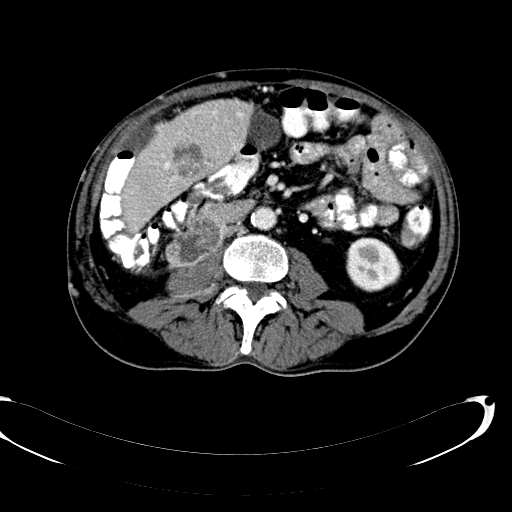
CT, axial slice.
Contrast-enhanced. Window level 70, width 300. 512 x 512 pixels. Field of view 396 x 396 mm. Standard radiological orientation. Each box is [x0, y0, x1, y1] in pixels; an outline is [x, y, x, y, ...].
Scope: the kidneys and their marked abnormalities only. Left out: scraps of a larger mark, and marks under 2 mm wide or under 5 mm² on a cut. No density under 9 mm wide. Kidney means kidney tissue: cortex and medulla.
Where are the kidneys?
The right kidney is not seen on this cut. The left renal parenchyma is at [345, 236, 403, 293], at the level of its lower third.
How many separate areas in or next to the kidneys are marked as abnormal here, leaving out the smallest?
None.
The left kidney shows no marked lesion here.